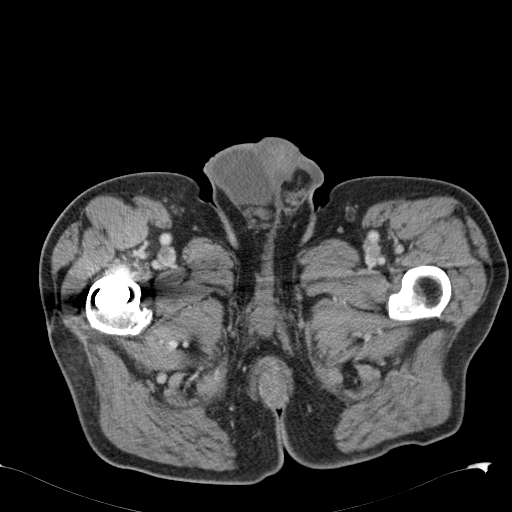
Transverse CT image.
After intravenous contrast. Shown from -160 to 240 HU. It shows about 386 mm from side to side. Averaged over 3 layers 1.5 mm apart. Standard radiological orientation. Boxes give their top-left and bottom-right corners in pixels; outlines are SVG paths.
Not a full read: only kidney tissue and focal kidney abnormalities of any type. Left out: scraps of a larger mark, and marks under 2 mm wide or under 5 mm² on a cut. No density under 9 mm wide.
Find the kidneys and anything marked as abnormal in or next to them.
The slice lies below the level of the kidney, by roughly 21 cm; no kidney tissue is cut.